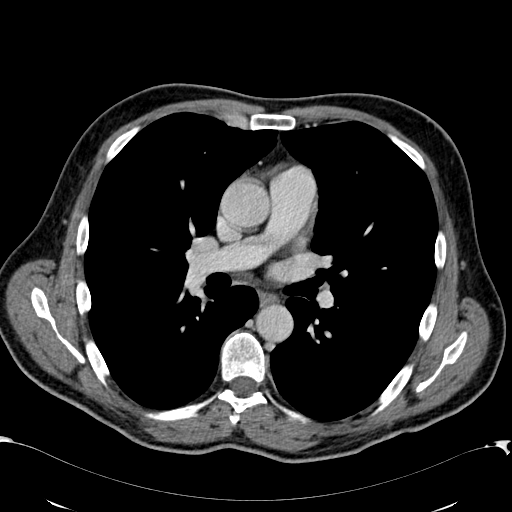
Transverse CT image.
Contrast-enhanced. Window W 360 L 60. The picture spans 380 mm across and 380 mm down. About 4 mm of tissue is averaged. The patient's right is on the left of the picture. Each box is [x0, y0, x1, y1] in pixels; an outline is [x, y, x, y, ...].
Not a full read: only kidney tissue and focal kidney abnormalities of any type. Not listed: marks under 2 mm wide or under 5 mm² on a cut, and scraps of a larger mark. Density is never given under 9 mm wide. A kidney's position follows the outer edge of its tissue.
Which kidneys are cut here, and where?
No kidney is on this slice, which lies roughly 12 cm above the level of the kidneys.
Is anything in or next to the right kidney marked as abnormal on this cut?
No.
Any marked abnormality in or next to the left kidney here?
No.